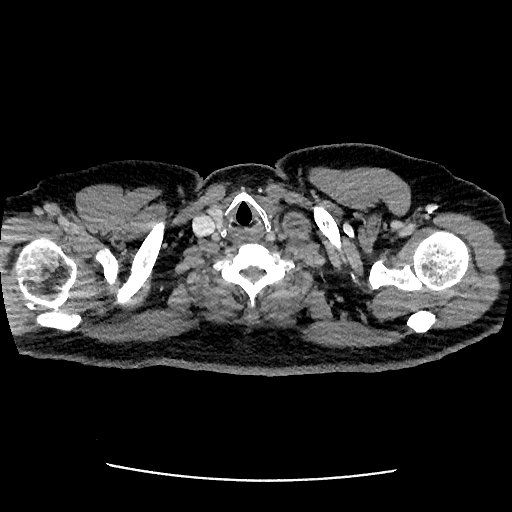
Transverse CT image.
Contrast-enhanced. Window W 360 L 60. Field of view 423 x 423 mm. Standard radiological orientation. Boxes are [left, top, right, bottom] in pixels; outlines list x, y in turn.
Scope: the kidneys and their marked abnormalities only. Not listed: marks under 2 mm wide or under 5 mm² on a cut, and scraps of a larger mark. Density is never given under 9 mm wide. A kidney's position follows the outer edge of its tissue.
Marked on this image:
No kidney is on this slice, which lies about 29 cm above the level of the kidneys.